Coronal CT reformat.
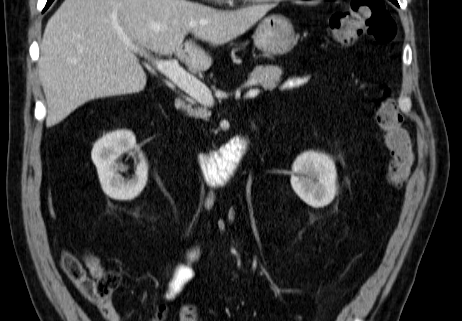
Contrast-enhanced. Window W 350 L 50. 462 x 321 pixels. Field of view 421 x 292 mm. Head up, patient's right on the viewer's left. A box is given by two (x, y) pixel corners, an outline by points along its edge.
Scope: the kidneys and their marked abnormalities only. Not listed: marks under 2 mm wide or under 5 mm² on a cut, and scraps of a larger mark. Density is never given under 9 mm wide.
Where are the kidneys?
Right kidney (89, 127)-(150, 202). The left renal parenchyma is at (288, 148)-(340, 210).
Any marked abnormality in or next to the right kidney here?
None to list on this cut.
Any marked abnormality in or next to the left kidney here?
No. The left kidney shows no marked abnormality here.